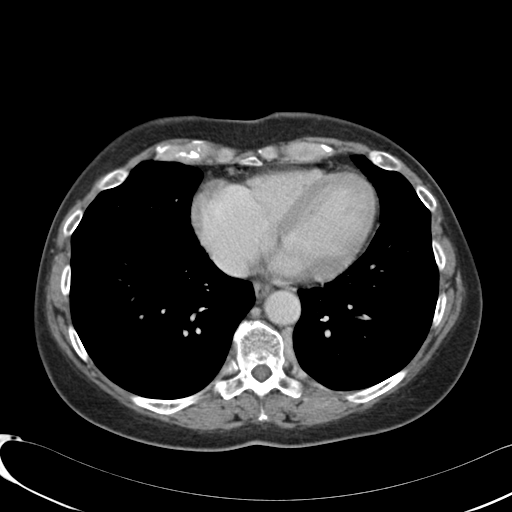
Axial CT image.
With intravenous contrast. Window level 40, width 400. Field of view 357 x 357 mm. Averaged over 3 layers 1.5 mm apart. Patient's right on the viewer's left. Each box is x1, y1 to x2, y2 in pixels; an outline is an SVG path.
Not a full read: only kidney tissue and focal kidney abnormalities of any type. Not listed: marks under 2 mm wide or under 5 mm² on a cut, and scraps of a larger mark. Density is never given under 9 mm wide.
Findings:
No kidney is on this slice, which lies roughly 7 cm above the level of the kidneys.